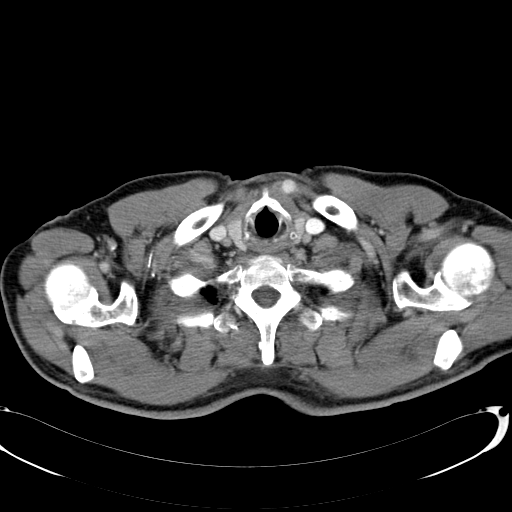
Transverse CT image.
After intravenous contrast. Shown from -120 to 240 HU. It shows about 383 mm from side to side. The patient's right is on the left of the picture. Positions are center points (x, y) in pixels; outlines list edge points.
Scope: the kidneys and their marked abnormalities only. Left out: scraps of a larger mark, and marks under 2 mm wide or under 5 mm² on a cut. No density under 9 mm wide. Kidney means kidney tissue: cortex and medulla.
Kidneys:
This slice is about 30 cm above the level of the kidneys and shows no kidney.